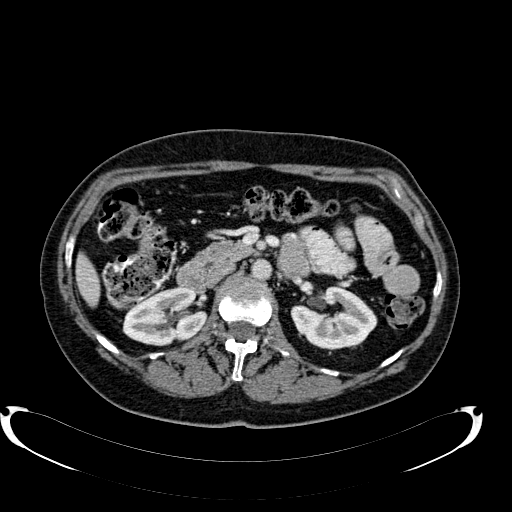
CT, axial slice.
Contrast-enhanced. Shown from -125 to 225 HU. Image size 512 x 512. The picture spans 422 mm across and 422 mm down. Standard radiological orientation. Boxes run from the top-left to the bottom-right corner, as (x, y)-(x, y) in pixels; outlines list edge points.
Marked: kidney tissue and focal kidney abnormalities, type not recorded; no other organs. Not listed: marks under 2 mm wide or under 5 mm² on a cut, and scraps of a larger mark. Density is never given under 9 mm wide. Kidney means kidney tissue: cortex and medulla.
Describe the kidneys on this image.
Right kidney tissue: outline (178, 288) (193, 290) (195, 294) (194, 301) (186, 309) (182, 309) (178, 312) (173, 312) (170, 308) (168, 308) (165, 312) (166, 322) (161, 326) (161, 327) (163, 328) (164, 326) (173, 326) (174, 328) (175, 328) (178, 320) (185, 317) (186, 315) (204, 312) (206, 314) (205, 324) (201, 327) (197, 334) (190, 337) (189, 339) (183, 341) (176, 340) (170, 343) (169, 345) (165, 346) (149, 345) (148, 343) (133, 340) (131, 337) (125, 334) (125, 332) (123, 331) (125, 318) (127, 313) (133, 307) (146, 301) (148, 298) (159, 294) (160, 292). Left kidney tissue: outline (330, 287) (338, 287) (352, 292) (353, 294) (358, 296) (375, 314) (375, 328) (369, 333) (366, 339) (357, 346) (335, 349) (318, 347) (309, 342) (307, 338) (304, 335) (302, 335) (296, 328) (294, 320) (292, 319) (291, 315) (291, 309) (294, 306) (303, 306) (311, 309) (316, 313) (324, 315) (327, 319) (334, 318) (337, 313) (345, 310) (345, 308) (340, 303) (326, 301) (326, 290); the slice crosses its mid portion.
No focal abnormality is marked in either kidney on this image.